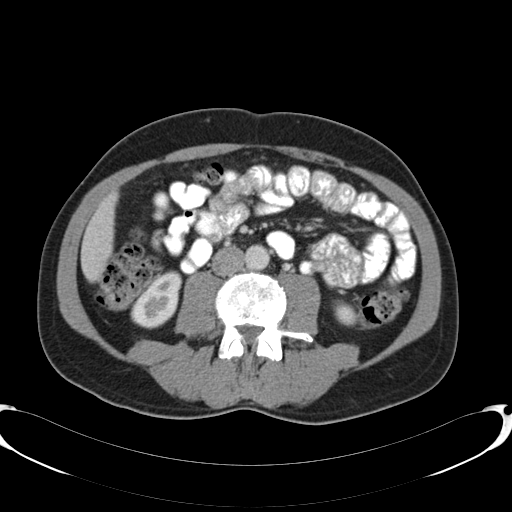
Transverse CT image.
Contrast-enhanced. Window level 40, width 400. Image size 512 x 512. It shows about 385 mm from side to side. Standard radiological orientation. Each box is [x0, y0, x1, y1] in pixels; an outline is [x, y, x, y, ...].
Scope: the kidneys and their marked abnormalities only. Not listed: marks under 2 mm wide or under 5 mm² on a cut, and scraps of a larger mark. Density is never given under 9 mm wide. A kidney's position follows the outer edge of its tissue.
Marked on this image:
Right kidney tissue: outline [174, 272, 179, 275, 181, 281, 181, 286, 178, 293, 178, 306, 174, 313, 166, 321, 154, 327, 143, 328, 139, 326, 133, 320, 133, 309, 135, 304, 156, 279, 167, 273], cut through its lower pole. Left kidney tissue: outline [338, 305, 350, 306, 355, 310, 357, 314, 357, 321, 354, 325, 344, 325, 339, 321, 337, 318, 337, 306], cut through its lower pole.
No focal lesion is recorded in either kidney on this cut.